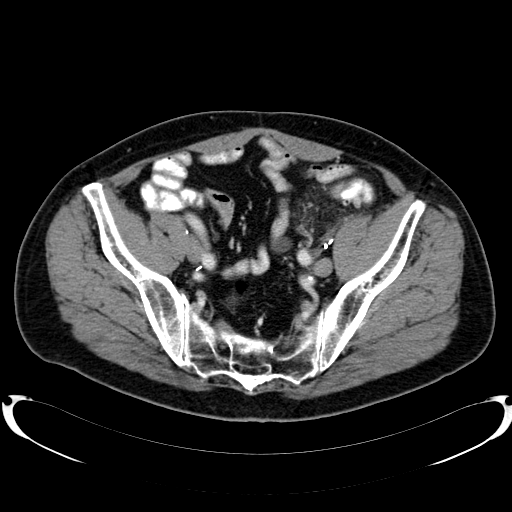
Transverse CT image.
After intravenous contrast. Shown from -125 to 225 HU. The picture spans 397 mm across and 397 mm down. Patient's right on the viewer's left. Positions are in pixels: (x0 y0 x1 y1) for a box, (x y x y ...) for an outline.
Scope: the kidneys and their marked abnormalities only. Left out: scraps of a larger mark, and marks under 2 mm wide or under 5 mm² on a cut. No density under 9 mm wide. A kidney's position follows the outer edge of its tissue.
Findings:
This slice is roughly 10 cm below the level of the kidneys and shows no kidney.